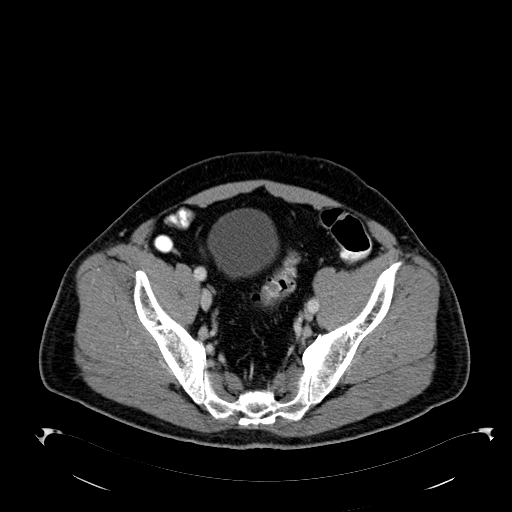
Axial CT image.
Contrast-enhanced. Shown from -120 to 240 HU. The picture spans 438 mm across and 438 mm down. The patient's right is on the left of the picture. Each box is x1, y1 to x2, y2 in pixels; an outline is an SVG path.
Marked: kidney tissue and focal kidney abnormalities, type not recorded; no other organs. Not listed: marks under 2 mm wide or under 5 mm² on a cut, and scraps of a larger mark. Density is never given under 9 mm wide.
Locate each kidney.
No kidney is on this slice, which lies about 10 cm below the level of the kidneys.
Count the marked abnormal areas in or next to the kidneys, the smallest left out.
None.